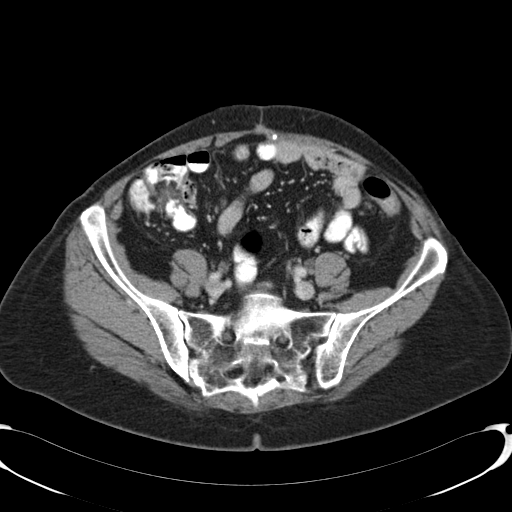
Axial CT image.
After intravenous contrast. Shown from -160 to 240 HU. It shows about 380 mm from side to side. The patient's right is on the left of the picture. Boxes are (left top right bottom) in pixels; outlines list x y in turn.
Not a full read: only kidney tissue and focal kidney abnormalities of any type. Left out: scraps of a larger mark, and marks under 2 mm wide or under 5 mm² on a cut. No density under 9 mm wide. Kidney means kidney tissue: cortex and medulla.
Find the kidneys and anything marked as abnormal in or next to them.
The slice lies below the level of the kidneys, by roughly 7 cm; no kidney tissue is cut.